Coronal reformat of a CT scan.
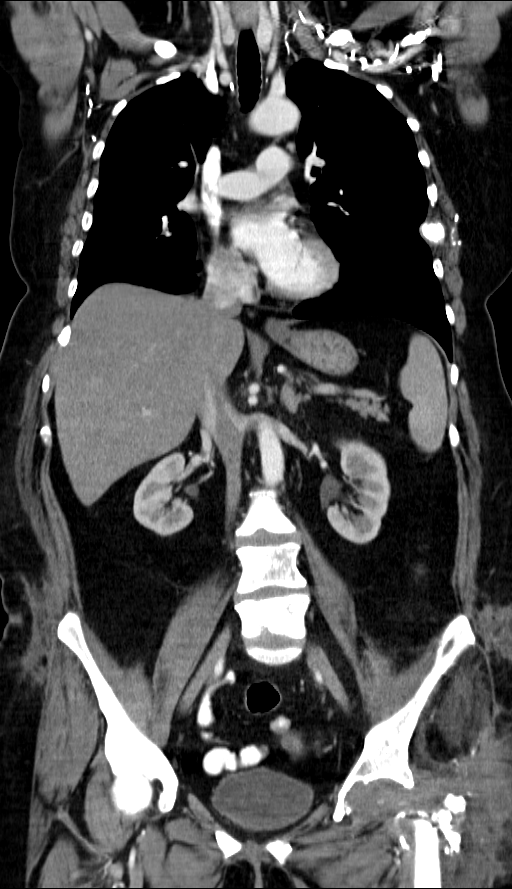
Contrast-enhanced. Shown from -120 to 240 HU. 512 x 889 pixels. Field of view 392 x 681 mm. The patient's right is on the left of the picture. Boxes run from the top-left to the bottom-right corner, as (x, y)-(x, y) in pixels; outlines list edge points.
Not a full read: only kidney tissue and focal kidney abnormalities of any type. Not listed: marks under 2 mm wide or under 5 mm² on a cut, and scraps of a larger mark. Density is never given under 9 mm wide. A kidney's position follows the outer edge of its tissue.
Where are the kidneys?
The right renal parenchyma is at (131, 451)-(195, 538). The left renal parenchyma is at (325, 439)-(393, 547).
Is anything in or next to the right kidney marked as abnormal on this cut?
No. The right kidney shows no marked focal lesion here.
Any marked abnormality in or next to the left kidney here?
No. No focal abnormality is marked in the left kidney on this image.